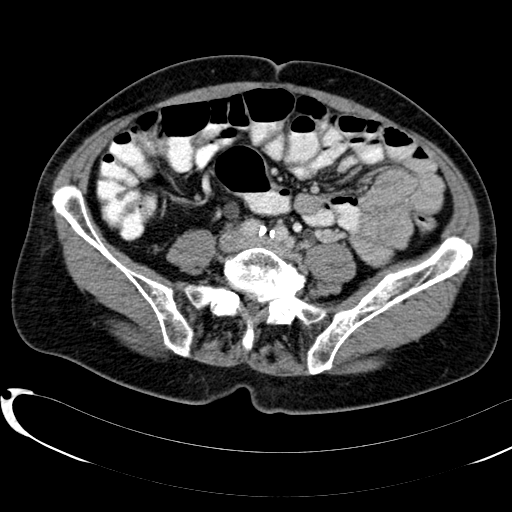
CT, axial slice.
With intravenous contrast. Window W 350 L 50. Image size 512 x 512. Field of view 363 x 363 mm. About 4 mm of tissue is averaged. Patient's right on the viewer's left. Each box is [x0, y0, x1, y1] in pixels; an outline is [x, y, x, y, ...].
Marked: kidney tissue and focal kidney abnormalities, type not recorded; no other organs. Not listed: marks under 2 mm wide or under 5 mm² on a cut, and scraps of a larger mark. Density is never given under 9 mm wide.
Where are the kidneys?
This slice is less than 3 cm below the level of the kidneys and shows no kidney.
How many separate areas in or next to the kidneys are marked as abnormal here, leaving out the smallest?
None.